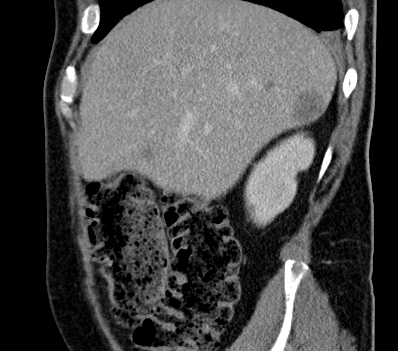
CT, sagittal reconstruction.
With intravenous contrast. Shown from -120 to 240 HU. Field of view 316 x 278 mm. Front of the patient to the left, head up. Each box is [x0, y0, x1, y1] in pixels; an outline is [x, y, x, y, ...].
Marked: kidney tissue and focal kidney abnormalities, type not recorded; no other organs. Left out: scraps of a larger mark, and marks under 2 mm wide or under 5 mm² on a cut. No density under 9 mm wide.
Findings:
Right kidney tissue: [242, 132, 317, 225].